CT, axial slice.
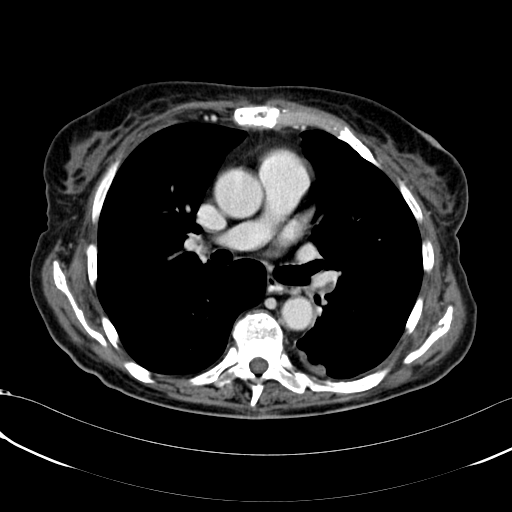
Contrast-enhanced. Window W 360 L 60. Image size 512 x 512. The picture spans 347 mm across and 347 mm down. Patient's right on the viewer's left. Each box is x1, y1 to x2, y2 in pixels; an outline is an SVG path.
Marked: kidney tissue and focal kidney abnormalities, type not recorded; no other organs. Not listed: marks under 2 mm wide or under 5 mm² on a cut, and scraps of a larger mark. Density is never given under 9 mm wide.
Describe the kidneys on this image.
The slice lies above the level of the kidneys, by roughly 11 cm; no kidney tissue is cut.